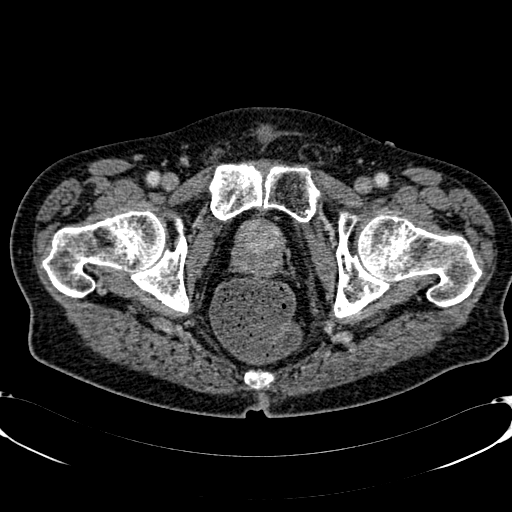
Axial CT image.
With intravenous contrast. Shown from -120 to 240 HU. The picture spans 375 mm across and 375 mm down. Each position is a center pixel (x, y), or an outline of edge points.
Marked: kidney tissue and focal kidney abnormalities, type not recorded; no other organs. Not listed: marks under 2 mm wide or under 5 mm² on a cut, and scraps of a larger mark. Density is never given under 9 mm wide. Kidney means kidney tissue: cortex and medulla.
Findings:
This slice is roughly 19 cm below the level of the kidneys and shows no kidney.